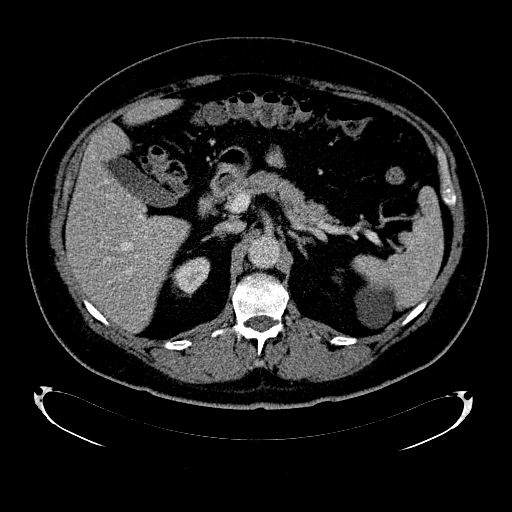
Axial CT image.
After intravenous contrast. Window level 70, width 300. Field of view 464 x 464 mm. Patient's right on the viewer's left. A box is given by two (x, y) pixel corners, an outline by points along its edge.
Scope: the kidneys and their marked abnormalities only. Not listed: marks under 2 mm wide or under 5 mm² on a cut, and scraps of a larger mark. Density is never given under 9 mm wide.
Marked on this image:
Right kidney tissue: outline (202, 257) (209, 261) (209, 274) (207, 278) (197, 291) (189, 293) (182, 291) (173, 282) (173, 275) (175, 270) (177, 267) (190, 260), cut through its upper pole. On the left, this cut meets only the focal lesion; it joins the kidney tissue on other slices.
40 mm focal lesion of the left kidney, outline (367, 285) (371, 285) (372, 287) (375, 285) (376, 288) (380, 289) (384, 286) (389, 287) (392, 289) (395, 296) (395, 306) (391, 314) (391, 319) (387, 324) (380, 328) (370, 328) (363, 324) (358, 318) (358, 309) (355, 303) (356, 295) (360, 290); average density 0 HU, close to water in density.
No focal abnormality is marked in the right kidney on this image.